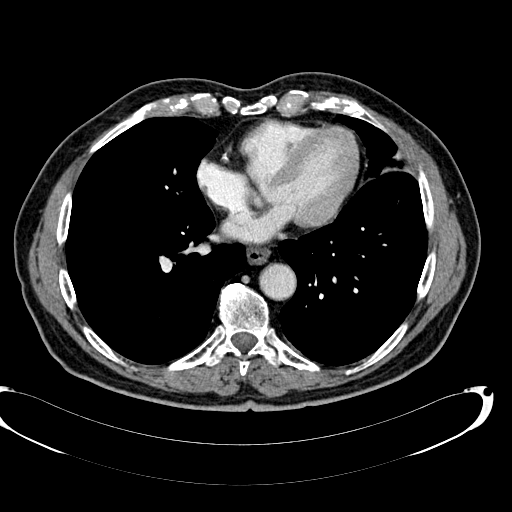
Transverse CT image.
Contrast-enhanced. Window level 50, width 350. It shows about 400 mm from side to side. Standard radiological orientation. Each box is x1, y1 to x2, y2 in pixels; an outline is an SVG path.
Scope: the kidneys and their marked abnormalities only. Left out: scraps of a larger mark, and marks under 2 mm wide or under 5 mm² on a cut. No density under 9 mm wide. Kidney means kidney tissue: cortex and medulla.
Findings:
No kidney is on this slice, which lies about 11 cm above the level of the kidney.